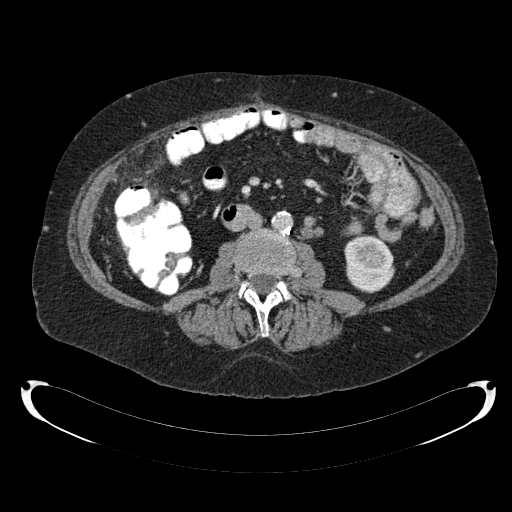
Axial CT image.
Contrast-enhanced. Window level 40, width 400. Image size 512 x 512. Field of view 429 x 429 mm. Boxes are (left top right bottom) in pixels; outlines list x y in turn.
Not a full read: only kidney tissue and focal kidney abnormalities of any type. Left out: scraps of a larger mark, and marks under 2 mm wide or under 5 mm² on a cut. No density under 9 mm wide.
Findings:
No right kidney on this image. Left kidney tissue: outline (359 236 375 236 376 238 383 241 389 248 390 252 393 254 393 264 395 270 394 276 390 280 390 282 381 290 375 292 366 292 359 290 350 283 346 276 345 247 348 242 358 238); the slice crosses its lower third.